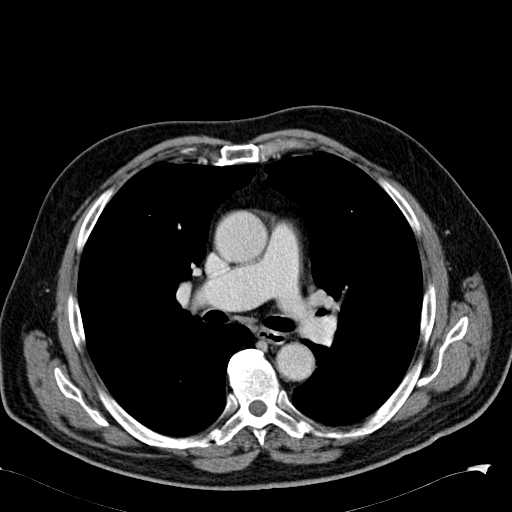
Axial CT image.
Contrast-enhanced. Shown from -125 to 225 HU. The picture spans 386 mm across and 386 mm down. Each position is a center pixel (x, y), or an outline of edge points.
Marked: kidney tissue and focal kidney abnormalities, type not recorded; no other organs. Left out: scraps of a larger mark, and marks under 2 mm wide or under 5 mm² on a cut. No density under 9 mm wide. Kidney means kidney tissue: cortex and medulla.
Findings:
The slice lies above the level of the kidney, by about 18 cm; no kidney tissue is cut.